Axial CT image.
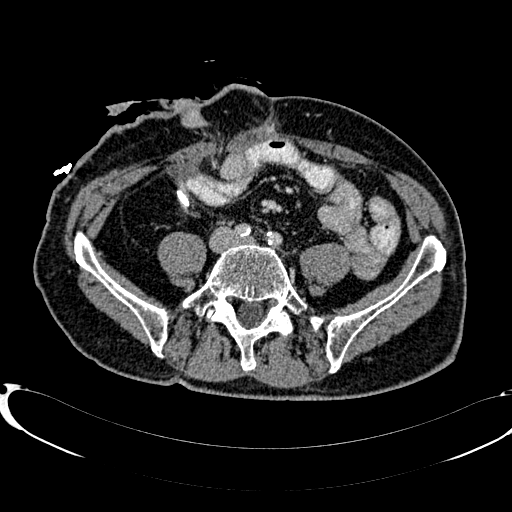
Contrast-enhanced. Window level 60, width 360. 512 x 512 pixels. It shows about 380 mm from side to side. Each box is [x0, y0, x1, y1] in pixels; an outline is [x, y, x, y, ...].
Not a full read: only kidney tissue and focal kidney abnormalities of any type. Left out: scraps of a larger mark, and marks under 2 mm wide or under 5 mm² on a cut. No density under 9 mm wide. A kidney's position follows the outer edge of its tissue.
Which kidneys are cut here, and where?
The slice lies below the level of the kidney, by less than 3 cm; no kidney tissue is cut.
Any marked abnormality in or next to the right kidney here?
No.
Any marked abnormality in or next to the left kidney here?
No.